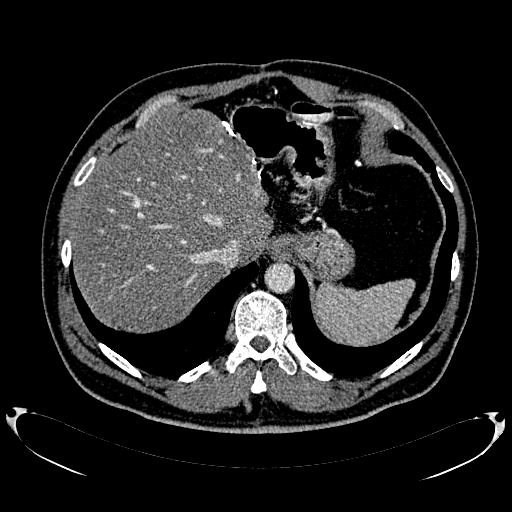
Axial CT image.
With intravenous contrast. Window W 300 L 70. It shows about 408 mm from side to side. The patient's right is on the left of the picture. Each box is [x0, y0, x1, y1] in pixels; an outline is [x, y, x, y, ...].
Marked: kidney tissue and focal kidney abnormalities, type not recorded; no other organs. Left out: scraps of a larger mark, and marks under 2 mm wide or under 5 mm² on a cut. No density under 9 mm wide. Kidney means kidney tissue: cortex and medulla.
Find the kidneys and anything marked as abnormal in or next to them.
The slice lies above the level of the kidneys, by about 6 cm; no kidney tissue is cut.